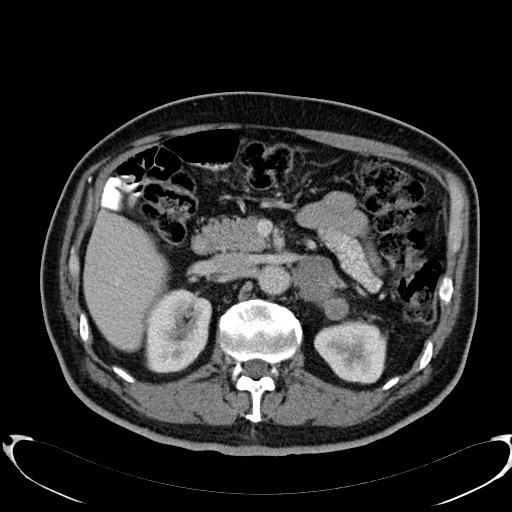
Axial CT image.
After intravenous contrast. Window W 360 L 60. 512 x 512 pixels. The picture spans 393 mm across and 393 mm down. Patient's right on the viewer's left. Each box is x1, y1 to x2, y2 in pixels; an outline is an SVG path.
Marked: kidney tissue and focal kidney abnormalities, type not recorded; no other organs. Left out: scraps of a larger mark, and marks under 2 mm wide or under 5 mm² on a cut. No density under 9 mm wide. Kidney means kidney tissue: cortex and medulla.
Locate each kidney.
Right kidney x1=144 y1=287 x2=213 y2=375, at the level of its upper pole. The left renal parenchyma is at x1=312 y1=321 x2=388 y2=385, cut through its upper pole.
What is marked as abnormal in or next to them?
No lesion is recorded in either kidney on this cut.